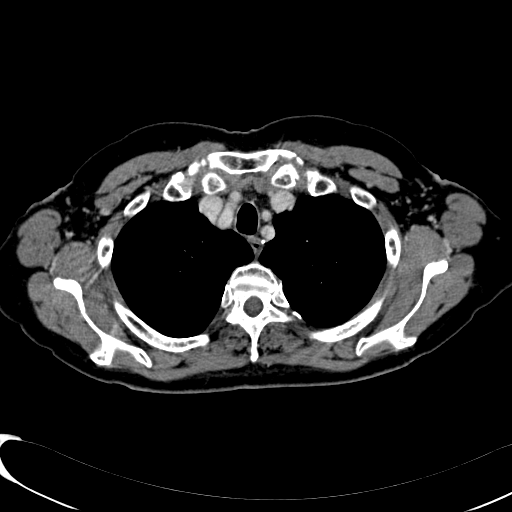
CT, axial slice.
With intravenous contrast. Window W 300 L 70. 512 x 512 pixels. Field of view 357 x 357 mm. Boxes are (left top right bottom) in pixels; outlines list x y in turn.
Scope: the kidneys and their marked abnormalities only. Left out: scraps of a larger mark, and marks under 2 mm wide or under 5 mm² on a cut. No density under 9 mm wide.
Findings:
No kidney is on this slice, which lies roughly 22 cm above the level of the kidneys.